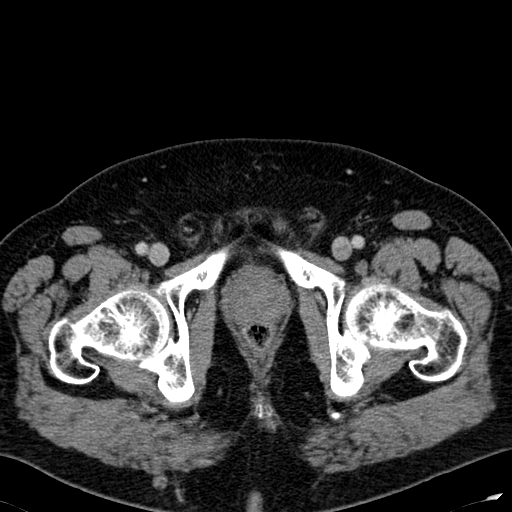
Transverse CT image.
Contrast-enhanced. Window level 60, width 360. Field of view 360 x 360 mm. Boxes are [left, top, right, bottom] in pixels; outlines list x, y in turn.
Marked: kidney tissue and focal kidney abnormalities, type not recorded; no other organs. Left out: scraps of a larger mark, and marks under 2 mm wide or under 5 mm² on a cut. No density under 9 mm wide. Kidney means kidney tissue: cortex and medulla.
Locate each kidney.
The slice lies below the level of the kidneys, by roughly 20 cm; no kidney tissue is cut.
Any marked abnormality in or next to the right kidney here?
No.
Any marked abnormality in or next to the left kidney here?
No.